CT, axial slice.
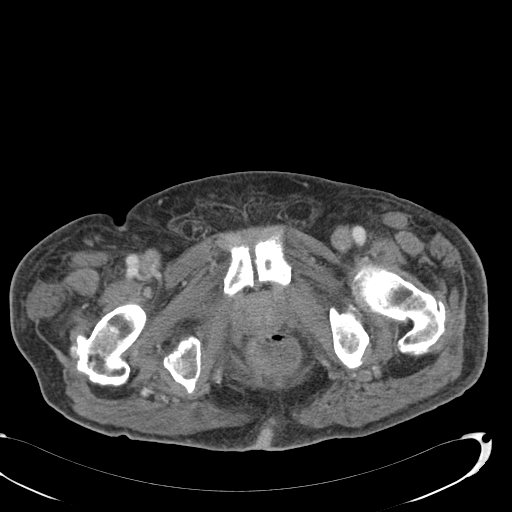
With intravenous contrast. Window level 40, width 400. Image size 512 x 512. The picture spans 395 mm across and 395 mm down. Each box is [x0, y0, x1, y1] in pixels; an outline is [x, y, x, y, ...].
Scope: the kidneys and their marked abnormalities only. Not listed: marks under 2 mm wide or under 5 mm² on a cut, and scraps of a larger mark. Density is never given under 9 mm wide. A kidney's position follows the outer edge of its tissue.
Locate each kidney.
This slice is about 15 cm below the level of the kidneys and shows no kidney.
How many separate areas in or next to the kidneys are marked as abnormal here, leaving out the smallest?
None.